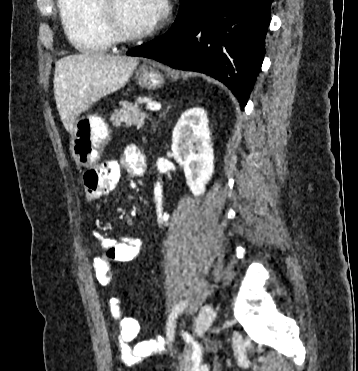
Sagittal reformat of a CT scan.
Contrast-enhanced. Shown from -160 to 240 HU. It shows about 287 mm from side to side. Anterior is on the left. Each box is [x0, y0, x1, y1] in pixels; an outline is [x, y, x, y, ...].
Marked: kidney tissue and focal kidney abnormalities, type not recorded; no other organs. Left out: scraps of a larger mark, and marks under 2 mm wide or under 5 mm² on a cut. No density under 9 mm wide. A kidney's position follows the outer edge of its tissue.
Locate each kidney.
Left kidney tissue: outline [195, 107, 203, 108, 207, 113, 207, 118, 209, 123, 207, 125, 210, 128, 211, 144, 214, 154, 214, 173, 210, 180, 205, 182, 205, 186, 202, 192, 197, 194, 193, 193, 188, 186, 185, 171, 178, 164, 176, 159, 172, 155, 171, 151, 174, 128, 179, 121, 182, 113].
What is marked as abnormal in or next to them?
No focal abnormality is recorded in the left kidney on this cut.